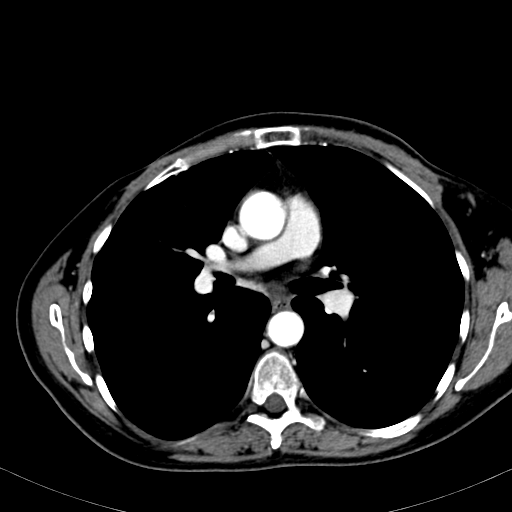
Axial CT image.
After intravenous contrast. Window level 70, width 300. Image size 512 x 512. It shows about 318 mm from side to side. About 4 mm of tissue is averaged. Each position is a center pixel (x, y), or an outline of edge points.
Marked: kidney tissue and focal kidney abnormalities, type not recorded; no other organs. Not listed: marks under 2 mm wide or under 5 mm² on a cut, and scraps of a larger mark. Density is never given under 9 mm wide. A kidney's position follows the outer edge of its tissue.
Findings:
This slice is roughly 14 cm above the level of the kidneys and shows no kidney.